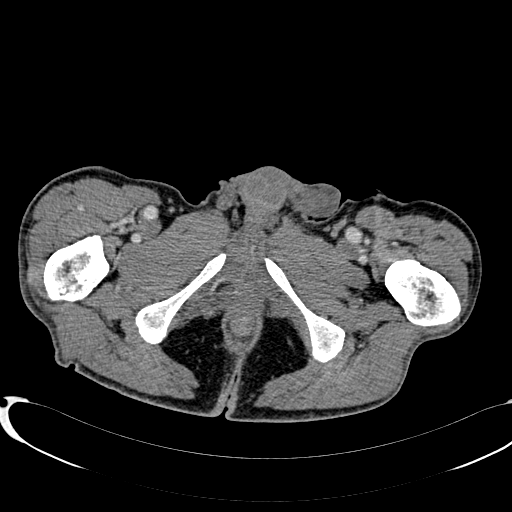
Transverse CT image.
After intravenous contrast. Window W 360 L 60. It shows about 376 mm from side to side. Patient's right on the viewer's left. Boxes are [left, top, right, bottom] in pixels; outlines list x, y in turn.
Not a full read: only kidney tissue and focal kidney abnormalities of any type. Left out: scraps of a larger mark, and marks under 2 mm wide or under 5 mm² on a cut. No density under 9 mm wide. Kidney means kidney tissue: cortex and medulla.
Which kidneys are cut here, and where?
This slice is roughly 24 cm below the level of the kidneys and shows no kidney.
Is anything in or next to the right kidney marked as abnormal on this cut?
No.
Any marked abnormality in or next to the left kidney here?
No.